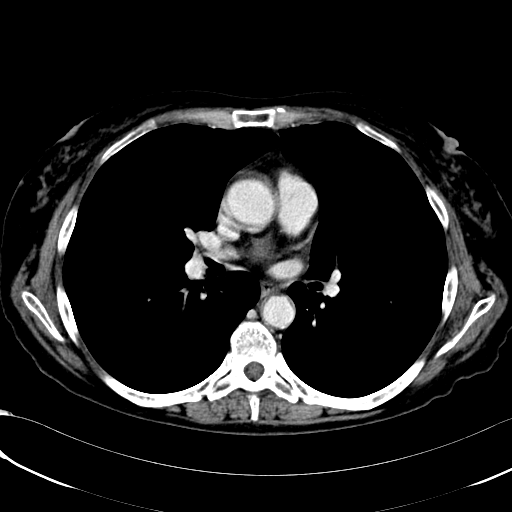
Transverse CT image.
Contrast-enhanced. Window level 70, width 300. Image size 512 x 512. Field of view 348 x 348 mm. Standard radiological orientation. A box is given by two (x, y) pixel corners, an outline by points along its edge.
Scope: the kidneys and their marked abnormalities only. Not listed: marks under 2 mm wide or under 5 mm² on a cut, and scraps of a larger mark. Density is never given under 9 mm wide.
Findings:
The slice lies above the level of the kidneys, by about 14 cm; no kidney tissue is cut.